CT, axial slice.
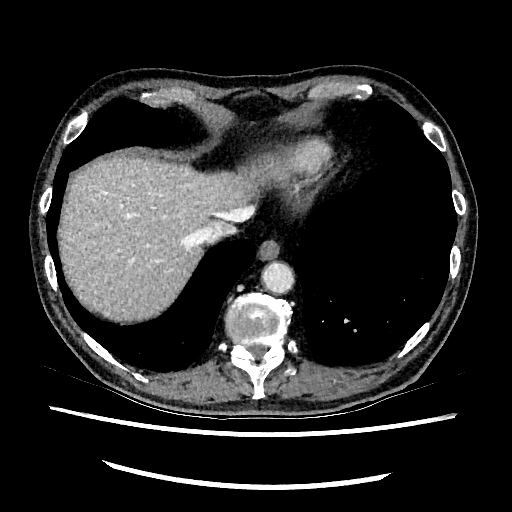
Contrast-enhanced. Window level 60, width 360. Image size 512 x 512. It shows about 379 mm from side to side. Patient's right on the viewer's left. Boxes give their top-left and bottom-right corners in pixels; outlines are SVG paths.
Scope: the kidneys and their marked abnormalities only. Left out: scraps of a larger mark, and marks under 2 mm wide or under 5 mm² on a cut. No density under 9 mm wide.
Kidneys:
This slice is about 6 cm above the level of the kidneys and shows no kidney.